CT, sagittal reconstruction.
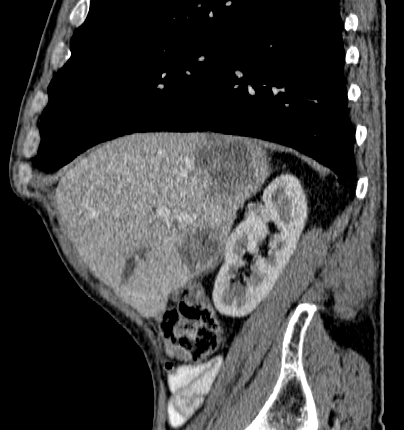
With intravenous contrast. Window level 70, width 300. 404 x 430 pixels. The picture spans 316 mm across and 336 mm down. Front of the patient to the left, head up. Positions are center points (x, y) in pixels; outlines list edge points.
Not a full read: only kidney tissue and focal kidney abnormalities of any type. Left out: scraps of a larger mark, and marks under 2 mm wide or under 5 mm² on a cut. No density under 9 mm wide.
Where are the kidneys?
Right kidney tissue: outline (281, 175) (291, 175) (299, 181) (300, 185) (303, 188) (305, 202) (307, 204) (307, 218) (305, 220) (302, 232) (296, 243) (293, 255) (284, 268) (284, 270) (281, 272) (280, 276) (267, 296) (254, 308) (251, 313) (249, 313) (245, 317) (237, 317) (235, 319) (231, 317) (224, 317) (214, 307) (213, 288) (217, 275) (221, 270) (223, 263) (225, 262) (226, 242) (230, 234) (234, 231) (241, 221) (243, 221) (249, 215) (251, 215) (254, 212) (255, 208) (261, 204) (263, 194) (266, 189) (277, 177).
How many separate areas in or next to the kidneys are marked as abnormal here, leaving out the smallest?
None.
No focal abnormality is recorded in the right kidney on this cut.